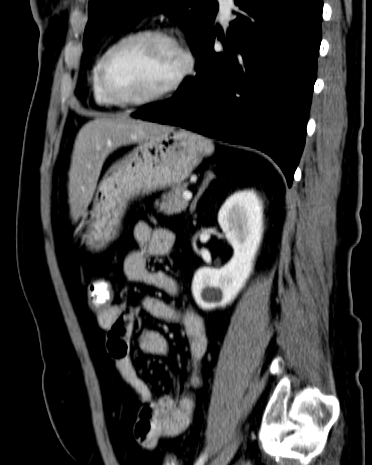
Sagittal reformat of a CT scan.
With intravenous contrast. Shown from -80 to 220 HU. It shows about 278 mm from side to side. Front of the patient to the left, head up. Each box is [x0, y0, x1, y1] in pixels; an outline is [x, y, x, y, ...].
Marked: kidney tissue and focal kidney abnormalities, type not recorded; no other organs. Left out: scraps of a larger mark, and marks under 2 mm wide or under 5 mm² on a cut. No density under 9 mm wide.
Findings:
Left kidney [189, 187, 265, 311].
17 by 13 mm focal abnormality of the left kidney, lower pole, outline [205, 285, 209, 285, 212, 287, 218, 287, 222, 291, 223, 298, 219, 303, 206, 303, 201, 300, 200, 293]; average density 15 HU, close to water in density.